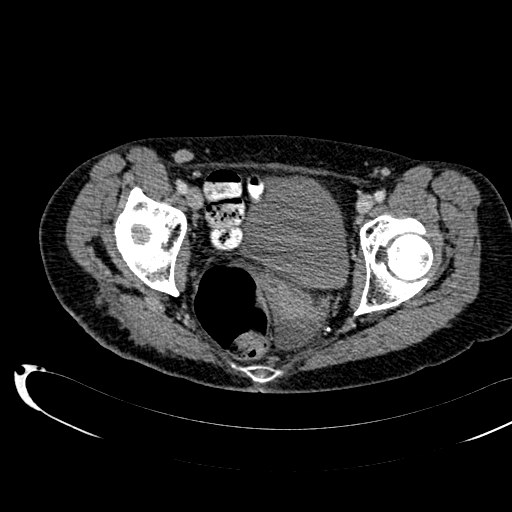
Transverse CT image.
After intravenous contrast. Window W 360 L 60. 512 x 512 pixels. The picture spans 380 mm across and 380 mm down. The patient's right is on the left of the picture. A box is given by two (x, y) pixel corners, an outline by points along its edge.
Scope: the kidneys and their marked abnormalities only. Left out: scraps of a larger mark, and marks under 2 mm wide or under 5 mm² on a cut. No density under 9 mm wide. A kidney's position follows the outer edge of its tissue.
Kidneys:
No kidney is on this slice, which lies roughly 18 cm below the level of the kidneys.